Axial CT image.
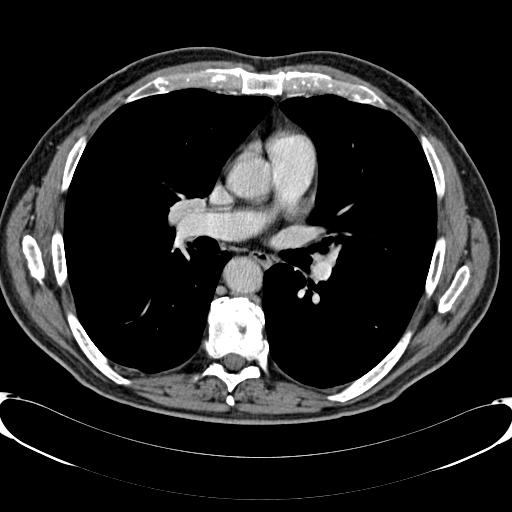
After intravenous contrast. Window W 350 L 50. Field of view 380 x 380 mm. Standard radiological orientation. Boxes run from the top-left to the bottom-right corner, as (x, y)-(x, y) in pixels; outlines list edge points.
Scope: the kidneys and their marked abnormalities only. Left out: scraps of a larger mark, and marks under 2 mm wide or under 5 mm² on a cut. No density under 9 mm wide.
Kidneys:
No kidney is on this slice, which lies roughly 14 cm above the level of the kidneys.